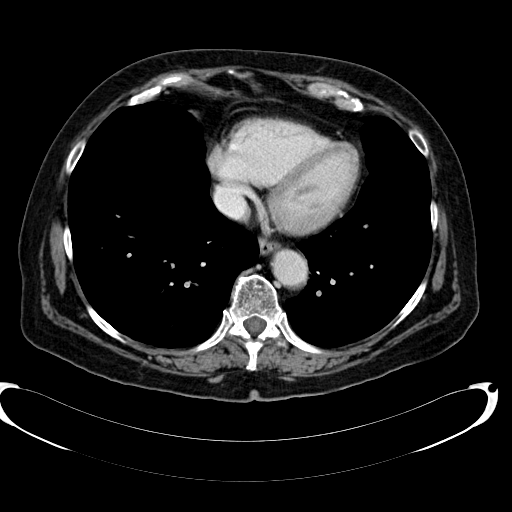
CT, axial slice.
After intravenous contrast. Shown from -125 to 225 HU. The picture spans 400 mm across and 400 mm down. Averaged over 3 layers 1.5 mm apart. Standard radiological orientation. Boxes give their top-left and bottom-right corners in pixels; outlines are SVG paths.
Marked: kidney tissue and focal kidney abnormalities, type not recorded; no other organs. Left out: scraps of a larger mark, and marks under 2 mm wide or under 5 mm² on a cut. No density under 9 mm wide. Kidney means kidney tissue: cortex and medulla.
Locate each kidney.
The slice lies above the level of the kidneys, by roughly 8 cm; no kidney tissue is cut.
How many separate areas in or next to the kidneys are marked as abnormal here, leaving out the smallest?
None.